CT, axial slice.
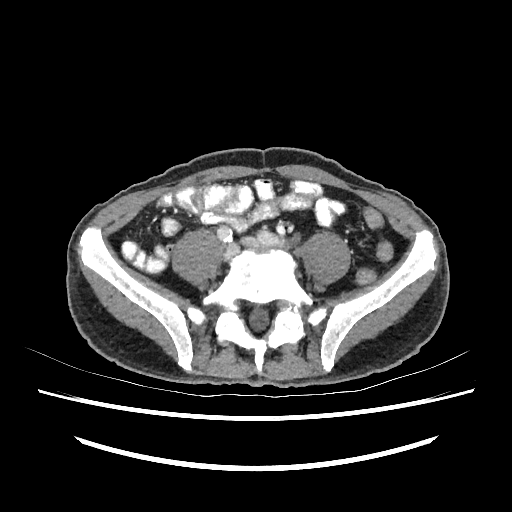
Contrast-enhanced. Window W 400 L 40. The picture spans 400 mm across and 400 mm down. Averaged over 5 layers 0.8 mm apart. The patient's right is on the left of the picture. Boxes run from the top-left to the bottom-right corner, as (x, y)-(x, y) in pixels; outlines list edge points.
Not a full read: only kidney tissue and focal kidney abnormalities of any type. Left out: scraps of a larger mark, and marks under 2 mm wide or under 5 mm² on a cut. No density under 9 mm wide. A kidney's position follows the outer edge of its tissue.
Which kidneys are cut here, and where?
The slice lies below the level of the kidneys, by roughly 5 cm; no kidney tissue is cut.
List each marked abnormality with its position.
None.